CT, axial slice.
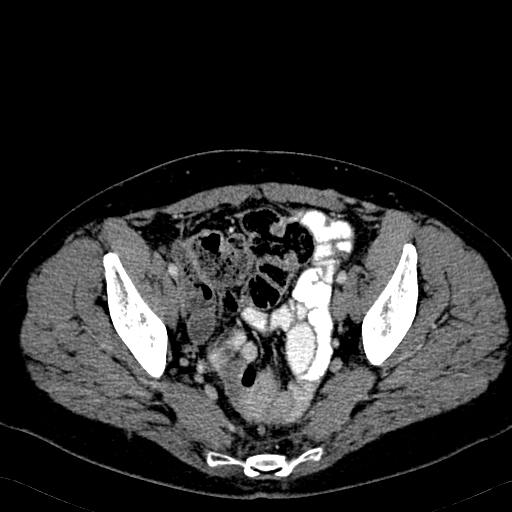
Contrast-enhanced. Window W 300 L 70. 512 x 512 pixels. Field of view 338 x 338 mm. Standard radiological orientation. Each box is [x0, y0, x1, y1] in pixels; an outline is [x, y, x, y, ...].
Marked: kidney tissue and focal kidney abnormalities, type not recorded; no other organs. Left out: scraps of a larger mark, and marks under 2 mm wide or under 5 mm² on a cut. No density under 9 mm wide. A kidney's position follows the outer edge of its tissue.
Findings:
No kidney is on this slice, which lies about 11 cm below the level of the kidneys.